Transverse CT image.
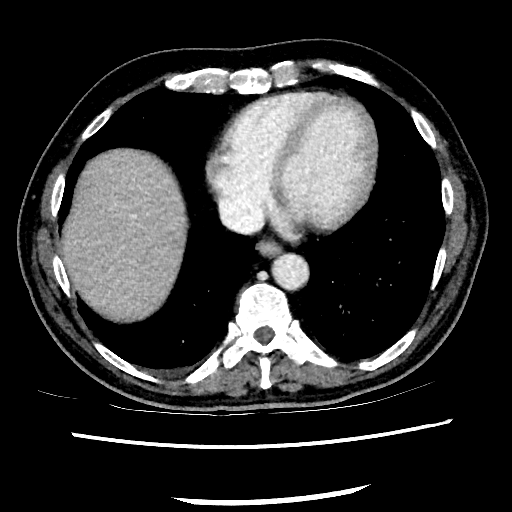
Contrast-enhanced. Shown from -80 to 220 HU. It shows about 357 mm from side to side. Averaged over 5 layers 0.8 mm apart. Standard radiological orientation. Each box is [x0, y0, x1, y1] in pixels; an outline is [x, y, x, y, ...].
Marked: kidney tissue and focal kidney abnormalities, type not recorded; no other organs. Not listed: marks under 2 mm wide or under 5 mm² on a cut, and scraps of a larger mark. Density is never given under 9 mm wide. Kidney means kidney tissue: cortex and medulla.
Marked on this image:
No kidney is on this slice, which lies roughly 6 cm above the level of the kidneys.